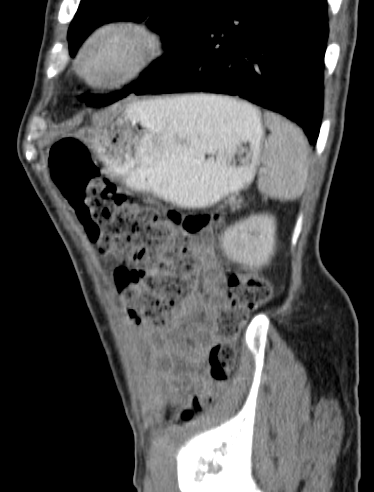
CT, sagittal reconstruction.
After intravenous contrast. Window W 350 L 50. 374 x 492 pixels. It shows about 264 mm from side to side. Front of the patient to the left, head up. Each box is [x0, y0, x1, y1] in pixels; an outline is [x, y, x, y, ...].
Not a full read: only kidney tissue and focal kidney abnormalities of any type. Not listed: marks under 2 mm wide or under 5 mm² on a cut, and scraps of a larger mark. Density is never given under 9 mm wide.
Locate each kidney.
Left kidney [218, 212, 277, 269].
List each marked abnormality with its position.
No focal abnormality is marked in the left kidney on this image.